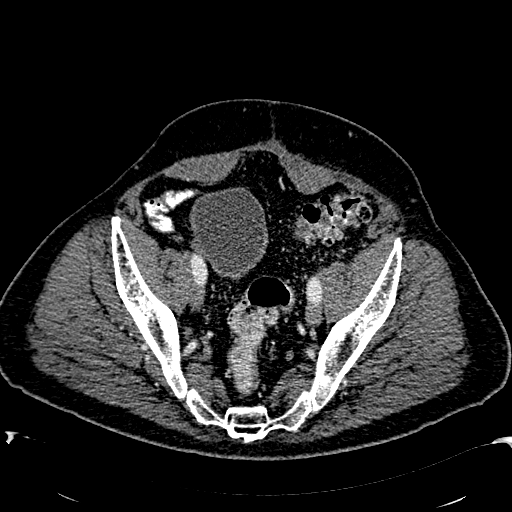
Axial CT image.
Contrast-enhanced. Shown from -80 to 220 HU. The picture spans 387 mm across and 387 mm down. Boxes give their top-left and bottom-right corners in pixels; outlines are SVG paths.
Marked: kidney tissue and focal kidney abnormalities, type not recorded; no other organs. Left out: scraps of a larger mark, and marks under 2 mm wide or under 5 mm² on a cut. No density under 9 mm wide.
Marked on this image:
The slice lies below the level of the kidneys, by roughly 12 cm; no kidney tissue is cut.